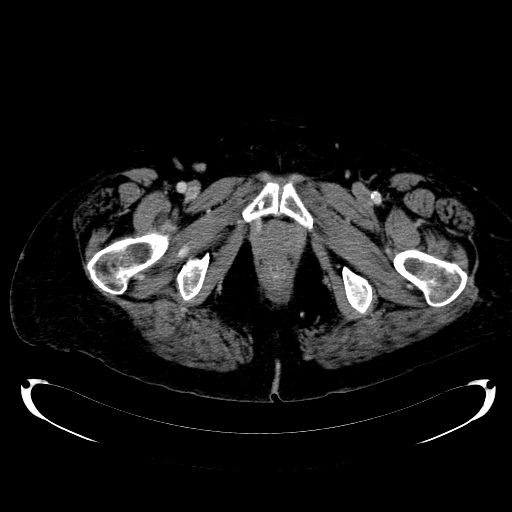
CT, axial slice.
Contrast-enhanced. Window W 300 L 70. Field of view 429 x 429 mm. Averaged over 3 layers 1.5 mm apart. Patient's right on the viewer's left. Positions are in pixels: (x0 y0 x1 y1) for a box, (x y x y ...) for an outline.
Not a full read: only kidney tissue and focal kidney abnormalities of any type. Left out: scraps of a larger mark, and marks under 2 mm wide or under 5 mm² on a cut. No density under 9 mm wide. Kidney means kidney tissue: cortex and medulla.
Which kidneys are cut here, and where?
No kidney is on this slice, which lies about 20 cm below the level of the kidney.
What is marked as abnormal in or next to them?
None.